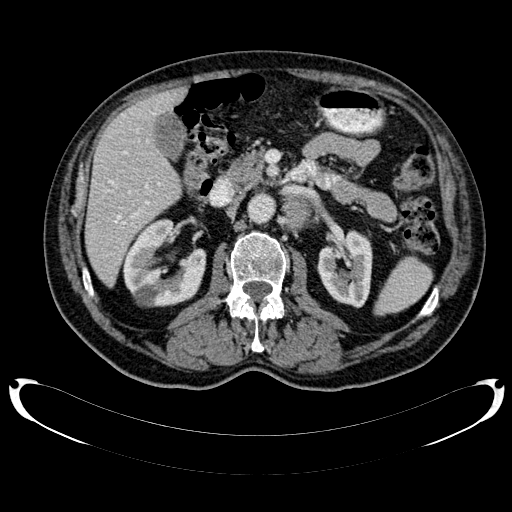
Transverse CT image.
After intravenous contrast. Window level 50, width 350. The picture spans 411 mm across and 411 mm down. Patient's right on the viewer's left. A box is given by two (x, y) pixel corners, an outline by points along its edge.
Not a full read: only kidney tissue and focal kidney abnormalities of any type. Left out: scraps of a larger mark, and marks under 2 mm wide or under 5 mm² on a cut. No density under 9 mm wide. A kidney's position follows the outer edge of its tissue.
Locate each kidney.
Right kidney tissue: outline (163, 219) (169, 219) (174, 223) (173, 231) (172, 234) (170, 232) (153, 253) (154, 258) (151, 266) (151, 268) (153, 270) (155, 270) (163, 265) (168, 267) (168, 272) (165, 275) (161, 274) (159, 276) (161, 279) (166, 279) (175, 276) (180, 270) (180, 260) (183, 258) (185, 259) (196, 249) (202, 249) (206, 252) (207, 262) (200, 286) (196, 294) (191, 299) (173, 306) (152, 307) (154, 299) (158, 294) (156, 288) (157, 287) (155, 286) (145, 285) (132, 294) (125, 284) (124, 263) (131, 246) (143, 230) (151, 223). The left renal parenchyma is at (316, 229)-(374, 310).
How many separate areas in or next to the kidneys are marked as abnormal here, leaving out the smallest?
One.
Focal lesion of the right kidney, posterolateral part, 21 by 17 mm, at (132, 284)-(159, 308); attenuation near 20 HU, near water density.
No focal lesion is recorded in the left kidney on this cut.